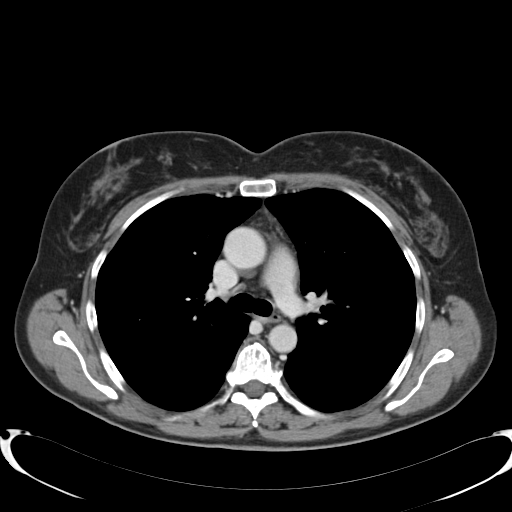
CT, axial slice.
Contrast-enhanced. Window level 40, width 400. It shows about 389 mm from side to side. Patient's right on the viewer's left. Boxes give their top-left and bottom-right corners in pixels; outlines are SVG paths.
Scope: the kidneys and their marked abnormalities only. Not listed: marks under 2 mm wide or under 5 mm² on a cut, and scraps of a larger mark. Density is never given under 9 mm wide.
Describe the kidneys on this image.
No kidney is on this slice, which lies about 15 cm above the level of the kidneys.